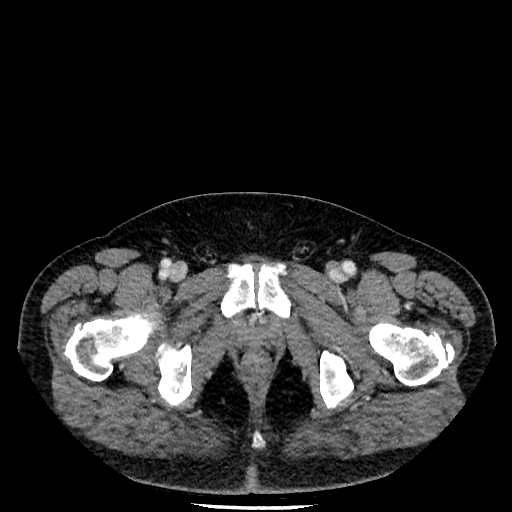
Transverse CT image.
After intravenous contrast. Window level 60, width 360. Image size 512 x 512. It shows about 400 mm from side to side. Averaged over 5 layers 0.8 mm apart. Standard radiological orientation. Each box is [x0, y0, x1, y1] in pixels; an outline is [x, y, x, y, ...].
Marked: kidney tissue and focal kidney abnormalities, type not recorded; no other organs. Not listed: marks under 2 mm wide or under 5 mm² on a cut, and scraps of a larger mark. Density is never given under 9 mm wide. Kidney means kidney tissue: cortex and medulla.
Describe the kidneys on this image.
No kidney is on this slice, which lies about 18 cm below the level of the kidney.